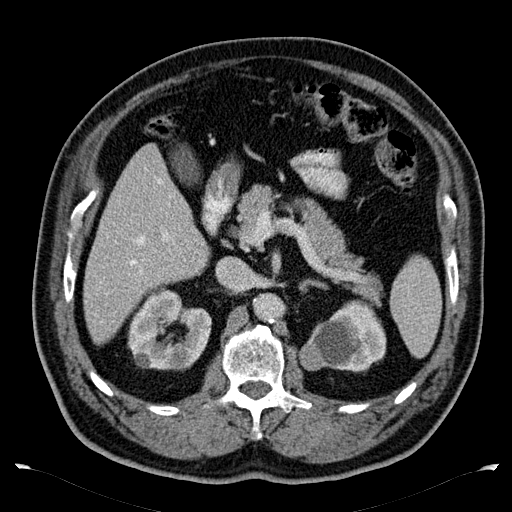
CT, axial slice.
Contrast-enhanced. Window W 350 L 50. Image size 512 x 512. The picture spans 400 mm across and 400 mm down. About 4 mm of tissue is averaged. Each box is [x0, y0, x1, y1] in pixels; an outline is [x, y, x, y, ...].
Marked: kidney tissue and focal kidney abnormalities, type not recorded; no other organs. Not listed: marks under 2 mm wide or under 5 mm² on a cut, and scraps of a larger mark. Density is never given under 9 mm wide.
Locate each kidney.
Right kidney tissue: outline [165, 292, 172, 292, 178, 297, 182, 310, 179, 318, 165, 320, 161, 324, 156, 337, 156, 342, 158, 344, 161, 344, 165, 347, 169, 344, 173, 345, 181, 341, 185, 337, 188, 331, 188, 326, 184, 321, 186, 312, 190, 308, 204, 309, 208, 312, 210, 318, 212, 319, 212, 324, 209, 326, 211, 328, 211, 333, 207, 341, 207, 345, 201, 355, 188, 369, 182, 369, 186, 363, 186, 358, 188, 354, 187, 352, 179, 347, 176, 348, 170, 356, 169, 362, 173, 368, 171, 370, 158, 370, 150, 368, 150, 357, 145, 352, 139, 352, 132, 356, 132, 351, 130, 348, 130, 328, 133, 318, 150, 296, 158, 296]. Left kidney tissue: outline [354, 302, 361, 302, 367, 305, 374, 312, 382, 328, 385, 338, 385, 352, 383, 355, 366, 369, 360, 372, 342, 369, 349, 362, 353, 351, 352, 336, 344, 324, 340, 322, 330, 321, 345, 306], cut through its upper third.
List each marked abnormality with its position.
Abnormality of the right kidney, at [132, 335, 137, 342]; only its edge is cut here.
Abnormality of the right kidney, posterolateral part, 15 x 13 mm, at [133, 351, 152, 370]; about 20 HU inside, close to water in density, lower than the kidney tissue beside it (about 100 HU).
Abnormality of the right kidney, at [152, 285, 165, 297]; only its edge is cut here.
The right kidney has an abnormality of 16 x 14 mm, posterior part, at [168, 346, 189, 369]; about 45 HU inside, lower than the kidney tissue beside it (about 90 HU).
46 x 35 mm abnormality of the left kidney, medial part, outline [327, 321, 336, 321, 345, 324, 351, 333, 353, 341, 353, 352, 350, 361, 347, 365, 343, 367, 331, 367, 326, 365, 322, 367, 320, 370, 308, 371, 303, 367, 299, 359, 301, 348, 306, 344, 314, 344, 314, 337, 316, 332, 320, 326]; average density 20 HU, hypodense to the adjacent parenchyma (85 HU).